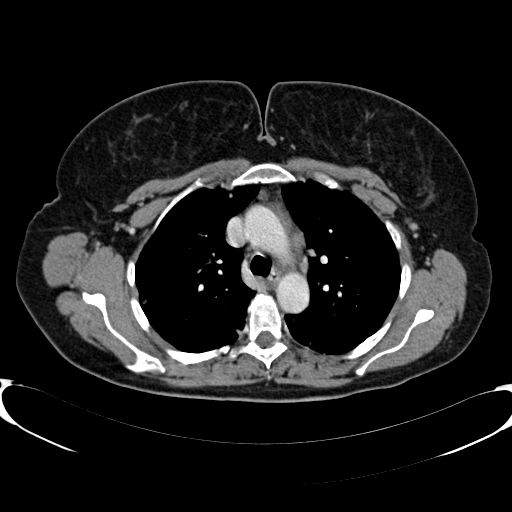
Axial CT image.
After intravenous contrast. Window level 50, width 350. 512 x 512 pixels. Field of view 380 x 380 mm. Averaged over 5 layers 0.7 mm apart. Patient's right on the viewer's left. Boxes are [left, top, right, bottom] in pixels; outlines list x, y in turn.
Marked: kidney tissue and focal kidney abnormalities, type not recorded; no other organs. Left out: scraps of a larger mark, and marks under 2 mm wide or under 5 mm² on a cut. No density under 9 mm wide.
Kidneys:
This slice is about 14 cm above the level of the kidneys and shows no kidney.